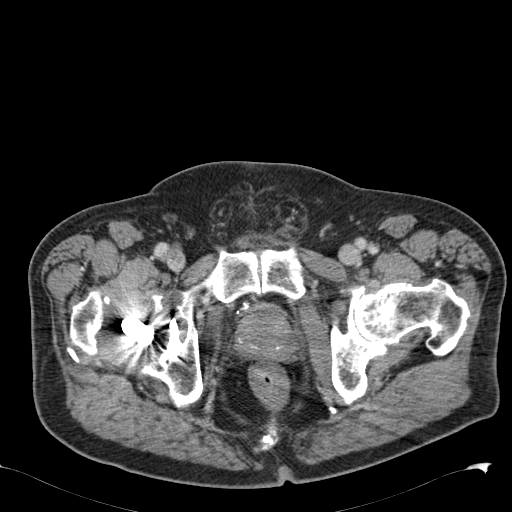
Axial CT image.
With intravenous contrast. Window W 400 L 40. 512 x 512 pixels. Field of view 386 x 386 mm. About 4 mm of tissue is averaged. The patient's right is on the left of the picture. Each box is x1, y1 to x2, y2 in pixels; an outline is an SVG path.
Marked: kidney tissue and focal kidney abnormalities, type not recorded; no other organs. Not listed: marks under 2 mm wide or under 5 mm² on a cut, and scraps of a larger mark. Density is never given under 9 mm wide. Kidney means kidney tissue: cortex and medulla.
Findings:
No kidney is on this slice, which lies roughly 16 cm below the level of the kidney.